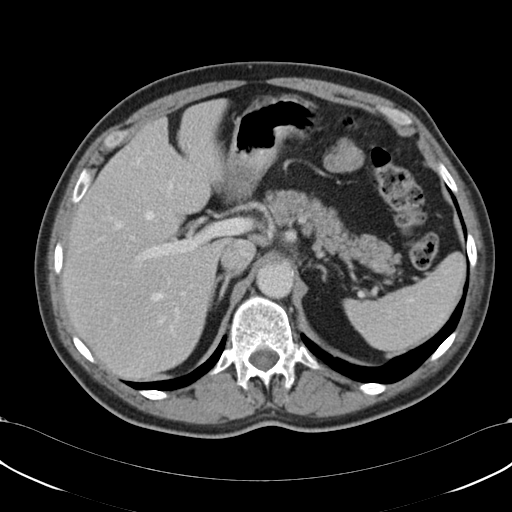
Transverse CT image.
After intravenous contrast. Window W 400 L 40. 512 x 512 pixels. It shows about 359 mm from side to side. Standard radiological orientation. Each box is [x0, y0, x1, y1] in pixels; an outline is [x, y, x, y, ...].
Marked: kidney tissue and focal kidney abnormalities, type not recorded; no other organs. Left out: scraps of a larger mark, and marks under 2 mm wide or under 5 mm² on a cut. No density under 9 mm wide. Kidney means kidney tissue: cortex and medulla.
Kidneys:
The slice lies above the level of the kidneys, by less than 3 cm; no kidney tissue is cut.